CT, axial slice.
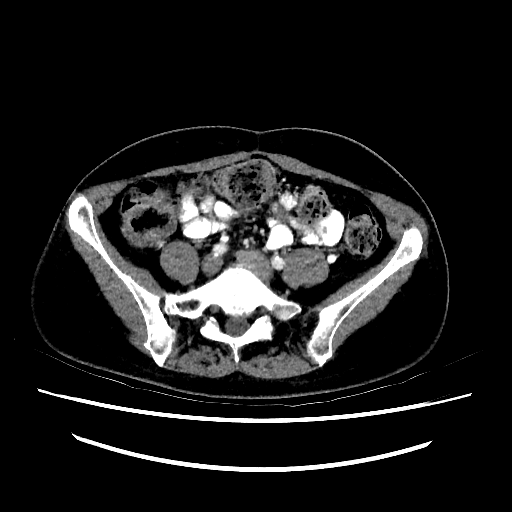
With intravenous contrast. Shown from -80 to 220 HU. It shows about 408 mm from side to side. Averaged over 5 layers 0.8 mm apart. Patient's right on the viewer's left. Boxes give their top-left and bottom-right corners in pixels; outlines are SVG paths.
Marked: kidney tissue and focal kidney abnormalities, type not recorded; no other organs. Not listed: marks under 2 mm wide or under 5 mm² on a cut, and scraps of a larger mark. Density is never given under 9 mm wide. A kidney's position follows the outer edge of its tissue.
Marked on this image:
The slice lies below the level of the kidneys, by about 6 cm; no kidney tissue is cut.